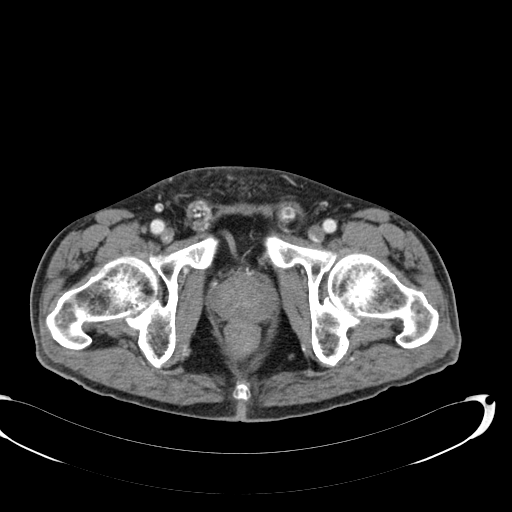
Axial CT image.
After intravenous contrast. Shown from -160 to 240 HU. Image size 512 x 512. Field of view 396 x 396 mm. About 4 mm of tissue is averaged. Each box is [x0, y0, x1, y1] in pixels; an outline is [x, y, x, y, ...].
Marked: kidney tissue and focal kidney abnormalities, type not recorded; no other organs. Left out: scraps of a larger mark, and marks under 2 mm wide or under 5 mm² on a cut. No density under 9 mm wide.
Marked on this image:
The slice lies below the level of the kidney, by about 18 cm; no kidney tissue is cut.